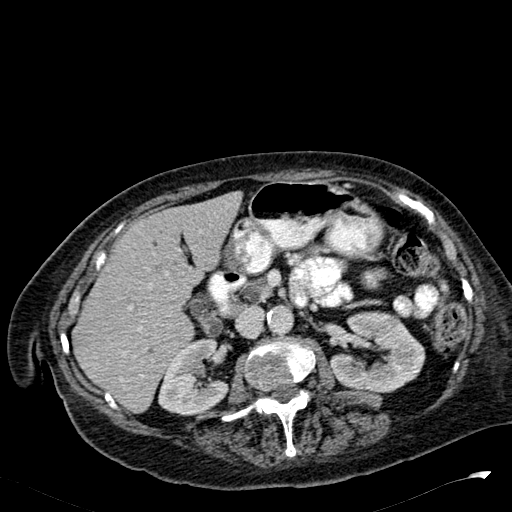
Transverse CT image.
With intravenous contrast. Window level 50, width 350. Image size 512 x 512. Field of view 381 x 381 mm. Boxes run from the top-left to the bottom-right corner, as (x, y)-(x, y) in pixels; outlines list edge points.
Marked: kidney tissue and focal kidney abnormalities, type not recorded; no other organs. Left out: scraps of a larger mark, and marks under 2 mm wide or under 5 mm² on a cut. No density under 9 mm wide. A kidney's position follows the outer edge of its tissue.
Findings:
Right kidney tissue: outline (204, 339) (214, 339) (217, 343) (217, 349) (212, 356) (207, 357) (199, 362) (202, 365) (202, 370) (193, 375) (195, 380) (193, 389) (197, 392) (203, 389) (206, 385) (210, 384) (213, 381) (223, 381) (227, 384) (228, 387) (226, 395) (221, 401) (207, 412) (199, 412) (192, 415) (181, 415) (163, 408) (159, 403) (159, 393) (168, 367) (179, 352) (194, 342), at the level of its interpolar region. Left kidney tissue: outline (363, 313) (384, 313) (393, 316) (395, 319) (398, 319) (403, 324) (404, 327) (423, 348) (424, 362) (421, 371) (415, 378) (409, 381) (399, 390) (392, 392) (372, 392) (362, 389) (351, 389) (342, 384) (333, 371) (331, 360) (336, 355) (348, 355) (351, 357) (352, 363) (355, 366) (366, 368) (369, 370) (373, 369) (380, 371) (384, 368) (387, 363) (385, 358) (387, 354) (386, 351) (376, 344) (374, 341) (366, 339) (356, 334) (348, 325) (349, 318), cut through its interpolar region.
Focal lesion of the left kidney, at (393, 315)-(399, 320); seen only at its margin on this cut.
No focal lesion is recorded in the right kidney on this cut.